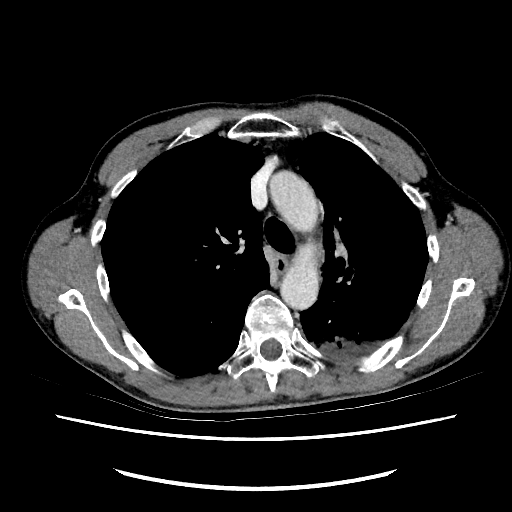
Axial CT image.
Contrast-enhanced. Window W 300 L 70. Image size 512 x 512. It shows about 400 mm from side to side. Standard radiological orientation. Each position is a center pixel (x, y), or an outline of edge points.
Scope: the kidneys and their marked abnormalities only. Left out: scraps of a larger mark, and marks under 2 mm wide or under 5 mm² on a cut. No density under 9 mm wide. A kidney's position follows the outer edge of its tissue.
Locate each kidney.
The slice lies above the level of the kidneys, by about 18 cm; no kidney tissue is cut.
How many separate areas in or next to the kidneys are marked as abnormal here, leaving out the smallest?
None.